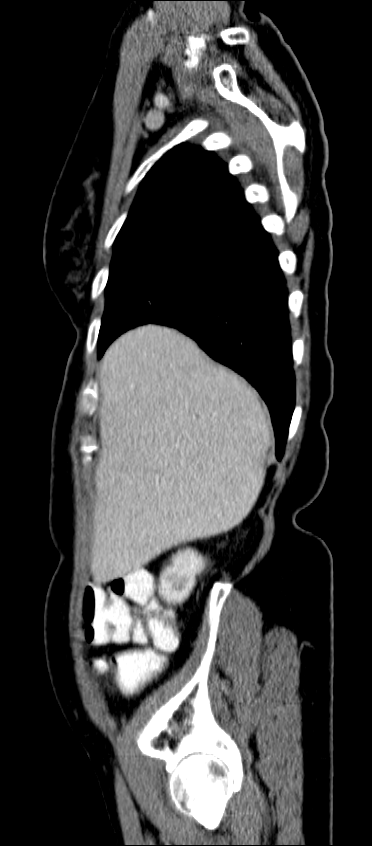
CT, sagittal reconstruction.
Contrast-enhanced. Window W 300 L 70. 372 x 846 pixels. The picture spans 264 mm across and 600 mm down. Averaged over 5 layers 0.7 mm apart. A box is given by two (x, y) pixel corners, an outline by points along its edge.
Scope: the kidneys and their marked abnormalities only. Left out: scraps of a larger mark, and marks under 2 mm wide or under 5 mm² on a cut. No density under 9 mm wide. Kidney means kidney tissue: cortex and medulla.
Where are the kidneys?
Right kidney (157, 547)-(205, 605).
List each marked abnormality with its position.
No abnormality is recorded in the right kidney on this cut.